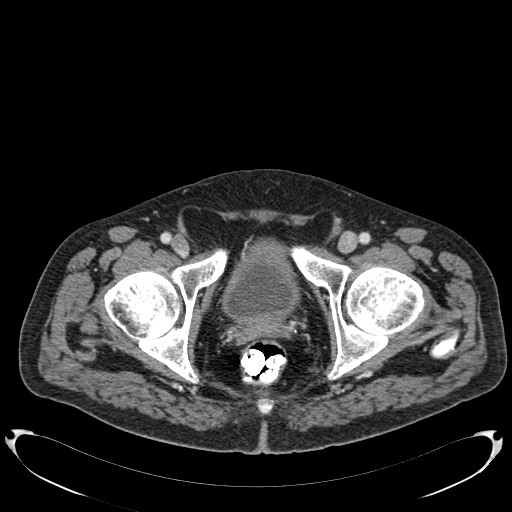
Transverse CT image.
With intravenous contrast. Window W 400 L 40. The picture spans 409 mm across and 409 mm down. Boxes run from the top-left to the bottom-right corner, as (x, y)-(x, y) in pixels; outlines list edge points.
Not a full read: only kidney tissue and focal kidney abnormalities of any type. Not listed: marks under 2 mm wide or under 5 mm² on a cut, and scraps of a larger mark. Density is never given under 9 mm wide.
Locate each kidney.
No kidney is on this slice, which lies roughly 19 cm below the level of the kidneys.
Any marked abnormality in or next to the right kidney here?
No.
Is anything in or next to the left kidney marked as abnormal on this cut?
No.